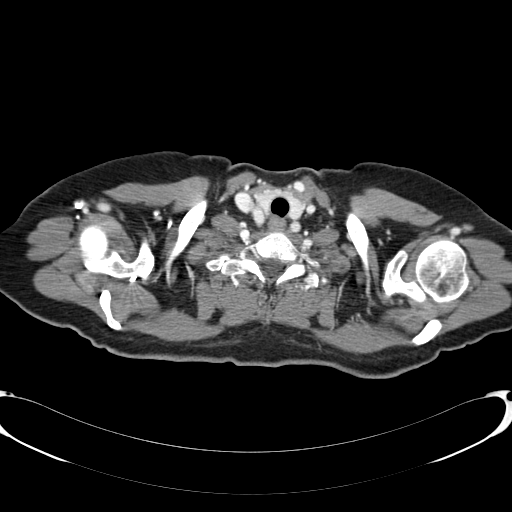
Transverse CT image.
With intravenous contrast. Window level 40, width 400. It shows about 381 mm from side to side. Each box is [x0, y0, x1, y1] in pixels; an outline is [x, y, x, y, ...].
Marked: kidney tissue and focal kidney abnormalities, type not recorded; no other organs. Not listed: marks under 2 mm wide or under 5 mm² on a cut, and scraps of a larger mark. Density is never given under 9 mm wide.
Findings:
The slice lies above the level of the kidneys, by roughly 21 cm; no kidney tissue is cut.